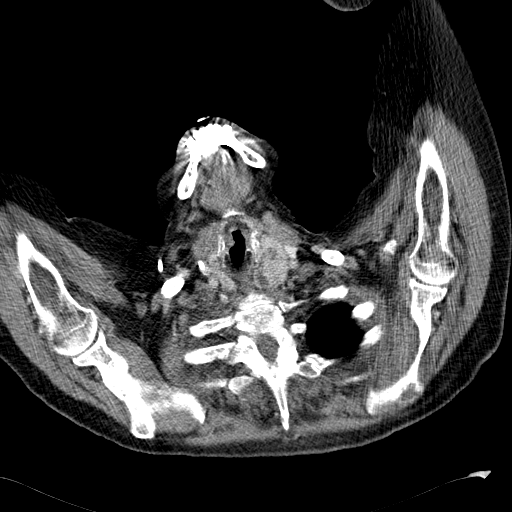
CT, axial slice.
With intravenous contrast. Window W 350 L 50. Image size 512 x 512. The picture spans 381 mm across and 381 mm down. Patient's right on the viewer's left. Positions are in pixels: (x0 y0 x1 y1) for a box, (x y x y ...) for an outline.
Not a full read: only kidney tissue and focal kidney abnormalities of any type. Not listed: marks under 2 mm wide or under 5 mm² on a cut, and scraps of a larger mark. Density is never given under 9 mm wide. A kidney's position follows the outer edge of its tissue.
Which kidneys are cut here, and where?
This slice is roughly 21 cm above the level of the kidneys and shows no kidney.
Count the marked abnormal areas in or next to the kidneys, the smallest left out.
None.